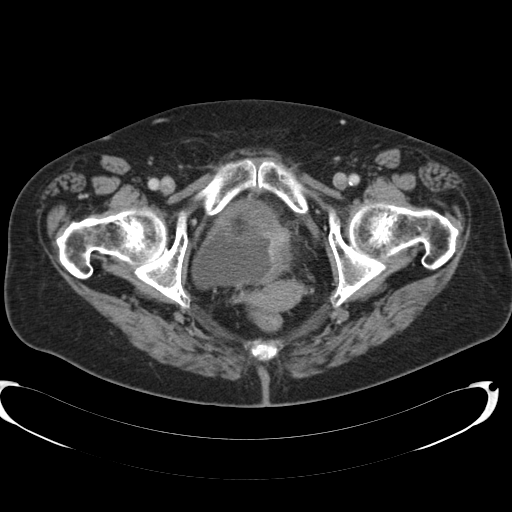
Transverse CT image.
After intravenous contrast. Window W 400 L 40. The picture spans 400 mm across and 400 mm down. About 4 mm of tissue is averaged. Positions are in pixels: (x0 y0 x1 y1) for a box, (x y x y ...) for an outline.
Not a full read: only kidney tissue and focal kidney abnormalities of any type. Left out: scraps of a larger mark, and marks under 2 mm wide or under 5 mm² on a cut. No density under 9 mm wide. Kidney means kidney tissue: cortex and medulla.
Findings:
This slice is roughly 15 cm below the level of the kidneys and shows no kidney.